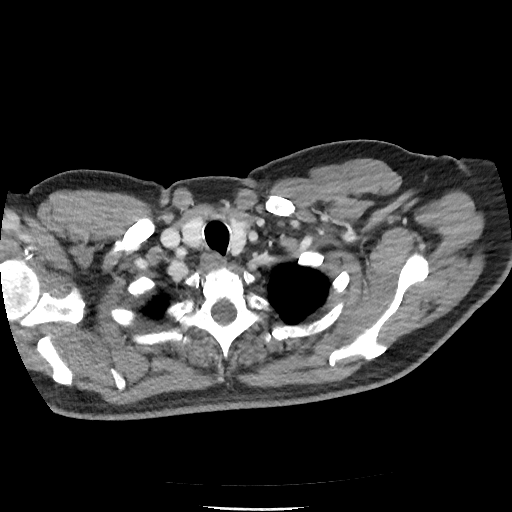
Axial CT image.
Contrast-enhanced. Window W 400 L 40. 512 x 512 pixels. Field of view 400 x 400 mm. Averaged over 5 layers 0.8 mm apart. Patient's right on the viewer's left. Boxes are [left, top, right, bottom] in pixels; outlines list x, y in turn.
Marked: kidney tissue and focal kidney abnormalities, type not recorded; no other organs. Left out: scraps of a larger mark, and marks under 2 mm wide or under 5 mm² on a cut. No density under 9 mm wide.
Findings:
The slice lies above the level of the kidney, by roughly 23 cm; no kidney tissue is cut.